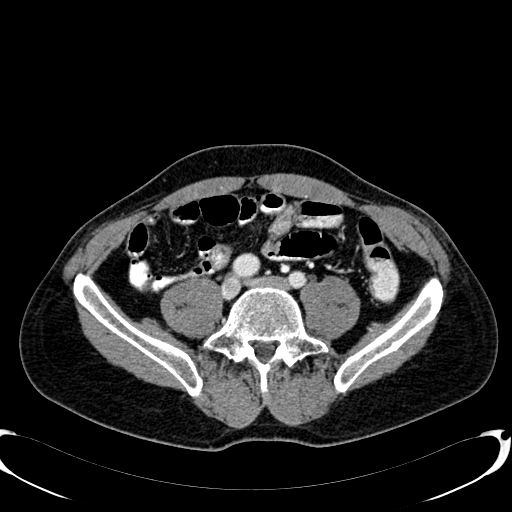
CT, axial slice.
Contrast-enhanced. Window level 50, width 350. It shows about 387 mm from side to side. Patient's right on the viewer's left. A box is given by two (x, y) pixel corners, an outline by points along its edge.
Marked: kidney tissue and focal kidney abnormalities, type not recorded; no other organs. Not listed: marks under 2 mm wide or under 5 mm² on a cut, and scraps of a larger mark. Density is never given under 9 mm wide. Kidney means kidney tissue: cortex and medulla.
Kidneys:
The slice lies below the level of the kidney, by about 9 cm; no kidney tissue is cut.